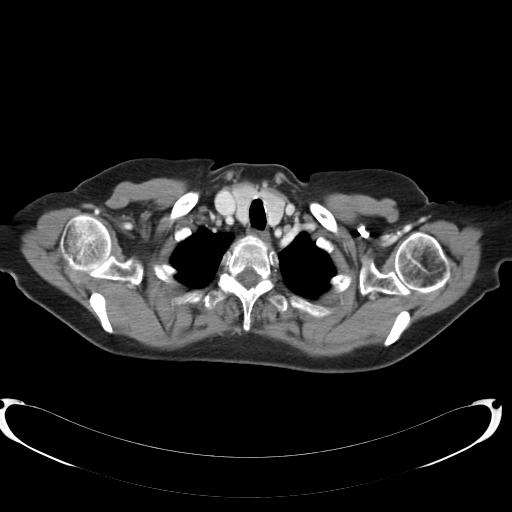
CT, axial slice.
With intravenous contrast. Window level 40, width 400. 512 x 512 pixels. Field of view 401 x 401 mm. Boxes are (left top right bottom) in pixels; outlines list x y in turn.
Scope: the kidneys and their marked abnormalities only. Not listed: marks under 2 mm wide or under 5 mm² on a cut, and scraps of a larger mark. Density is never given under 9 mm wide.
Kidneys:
No kidney is on this slice, which lies about 22 cm above the level of the kidneys.